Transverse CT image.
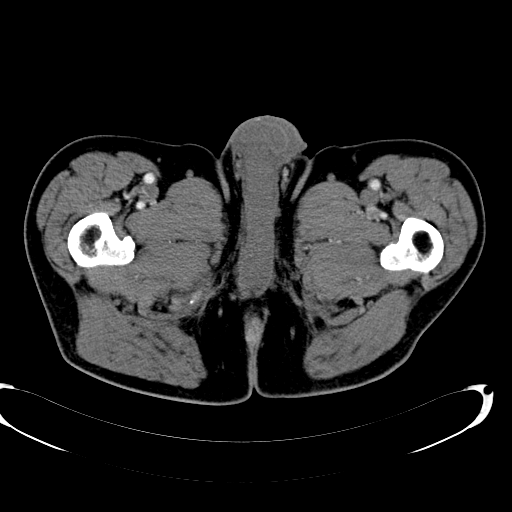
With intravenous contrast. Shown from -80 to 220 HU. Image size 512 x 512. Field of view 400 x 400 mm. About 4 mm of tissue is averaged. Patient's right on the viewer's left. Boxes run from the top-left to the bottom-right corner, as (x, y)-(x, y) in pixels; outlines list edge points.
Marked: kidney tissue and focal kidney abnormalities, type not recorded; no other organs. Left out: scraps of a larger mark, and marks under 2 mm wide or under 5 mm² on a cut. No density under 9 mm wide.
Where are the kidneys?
No kidney is on this slice, which lies roughly 24 cm below the level of the kidney.
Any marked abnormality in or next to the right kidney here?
No.
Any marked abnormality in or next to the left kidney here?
No.